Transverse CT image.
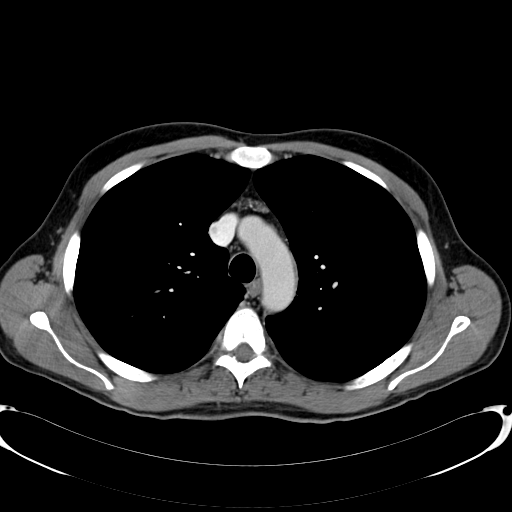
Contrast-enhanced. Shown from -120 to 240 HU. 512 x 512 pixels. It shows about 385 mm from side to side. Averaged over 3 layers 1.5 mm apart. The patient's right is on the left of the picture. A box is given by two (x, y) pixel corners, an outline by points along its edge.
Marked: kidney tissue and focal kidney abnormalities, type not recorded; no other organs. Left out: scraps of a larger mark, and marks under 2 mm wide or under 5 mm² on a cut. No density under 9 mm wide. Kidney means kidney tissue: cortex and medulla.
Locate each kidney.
The slice lies above the level of the kidneys, by about 22 cm; no kidney tissue is cut.
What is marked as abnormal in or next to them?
None.